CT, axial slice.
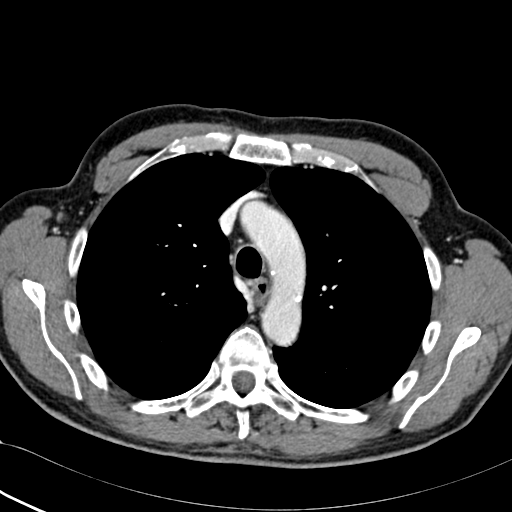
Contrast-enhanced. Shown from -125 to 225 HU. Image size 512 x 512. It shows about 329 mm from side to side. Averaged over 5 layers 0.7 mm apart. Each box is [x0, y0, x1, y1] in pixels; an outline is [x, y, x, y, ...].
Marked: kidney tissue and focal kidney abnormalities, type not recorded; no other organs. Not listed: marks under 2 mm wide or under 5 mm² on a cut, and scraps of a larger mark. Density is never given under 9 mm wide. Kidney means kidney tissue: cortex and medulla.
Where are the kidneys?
The slice lies above the level of the kidney, by about 19 cm; no kidney tissue is cut.
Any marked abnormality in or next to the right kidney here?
No.
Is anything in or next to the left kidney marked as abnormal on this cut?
No.